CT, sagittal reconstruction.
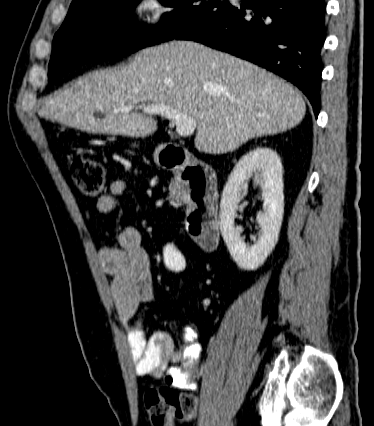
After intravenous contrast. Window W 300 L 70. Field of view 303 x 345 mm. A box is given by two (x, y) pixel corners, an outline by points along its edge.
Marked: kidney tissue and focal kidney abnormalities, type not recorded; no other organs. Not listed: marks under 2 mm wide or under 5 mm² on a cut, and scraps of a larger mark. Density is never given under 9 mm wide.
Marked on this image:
Right kidney tissue: (218, 146)-(286, 272).
The right kidney shows no marked lesion here.